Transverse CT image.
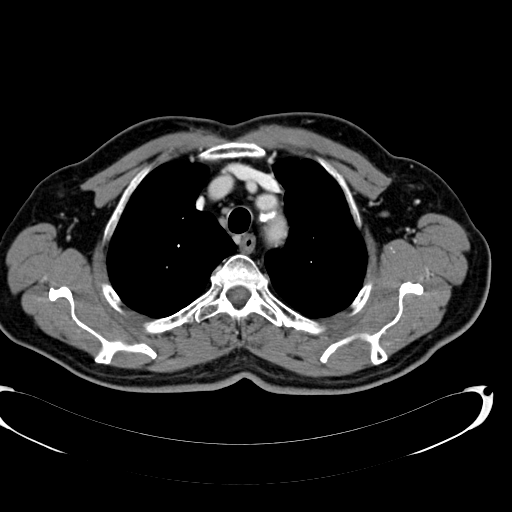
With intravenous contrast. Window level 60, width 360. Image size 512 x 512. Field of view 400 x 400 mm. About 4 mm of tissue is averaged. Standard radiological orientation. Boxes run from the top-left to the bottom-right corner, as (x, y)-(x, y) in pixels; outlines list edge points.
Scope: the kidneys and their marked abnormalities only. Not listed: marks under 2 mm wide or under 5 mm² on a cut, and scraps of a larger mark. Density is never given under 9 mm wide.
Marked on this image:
No kidney is on this slice, which lies about 24 cm above the level of the kidney.